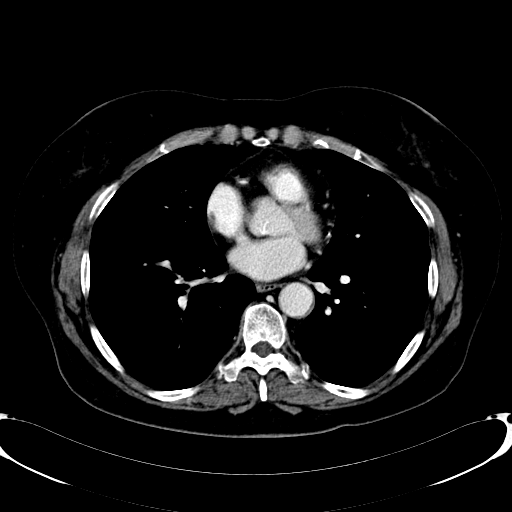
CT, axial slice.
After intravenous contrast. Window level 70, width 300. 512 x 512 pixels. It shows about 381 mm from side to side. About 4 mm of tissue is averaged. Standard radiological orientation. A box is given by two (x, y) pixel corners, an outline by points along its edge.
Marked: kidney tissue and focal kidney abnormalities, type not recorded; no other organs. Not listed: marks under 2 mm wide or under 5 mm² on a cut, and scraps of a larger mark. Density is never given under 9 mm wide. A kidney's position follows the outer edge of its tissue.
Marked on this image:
The slice lies above the level of the kidney, by about 9 cm; no kidney tissue is cut.